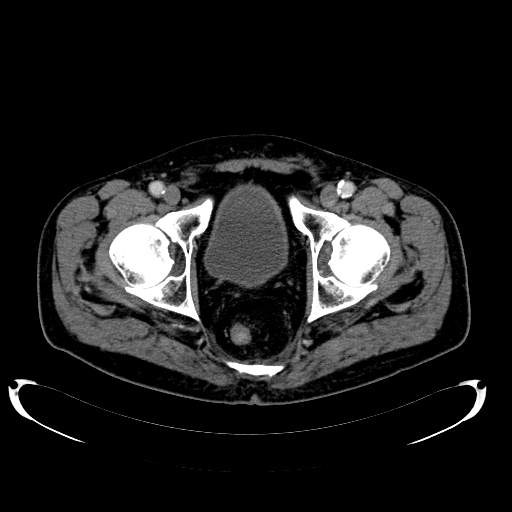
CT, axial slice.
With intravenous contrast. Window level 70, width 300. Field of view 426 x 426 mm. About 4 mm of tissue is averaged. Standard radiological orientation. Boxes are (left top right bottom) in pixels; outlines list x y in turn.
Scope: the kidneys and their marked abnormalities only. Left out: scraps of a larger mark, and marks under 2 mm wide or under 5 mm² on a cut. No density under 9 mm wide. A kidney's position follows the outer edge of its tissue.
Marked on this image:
No kidney is on this slice, which lies roughly 15 cm below the level of the kidneys.